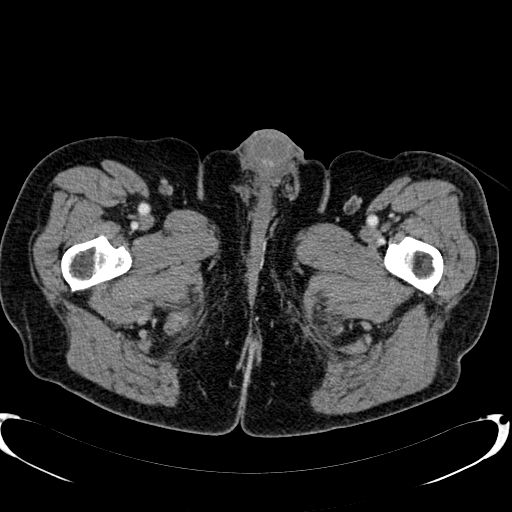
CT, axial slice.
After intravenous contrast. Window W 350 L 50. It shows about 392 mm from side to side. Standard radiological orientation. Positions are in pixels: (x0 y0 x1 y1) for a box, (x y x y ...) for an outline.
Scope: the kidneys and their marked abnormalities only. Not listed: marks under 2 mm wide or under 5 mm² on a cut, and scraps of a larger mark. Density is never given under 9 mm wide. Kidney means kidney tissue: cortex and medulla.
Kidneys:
This slice is about 22 cm below the level of the kidneys and shows no kidney.